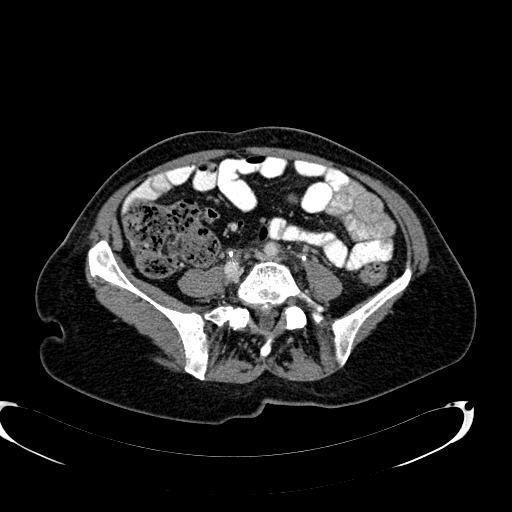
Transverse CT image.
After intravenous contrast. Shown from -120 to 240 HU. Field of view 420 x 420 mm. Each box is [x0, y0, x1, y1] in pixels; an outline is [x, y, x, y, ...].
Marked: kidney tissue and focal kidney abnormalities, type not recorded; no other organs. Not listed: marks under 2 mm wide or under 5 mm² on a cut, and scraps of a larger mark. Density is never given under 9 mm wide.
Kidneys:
The slice lies below the level of the kidneys, by roughly 6 cm; no kidney tissue is cut.